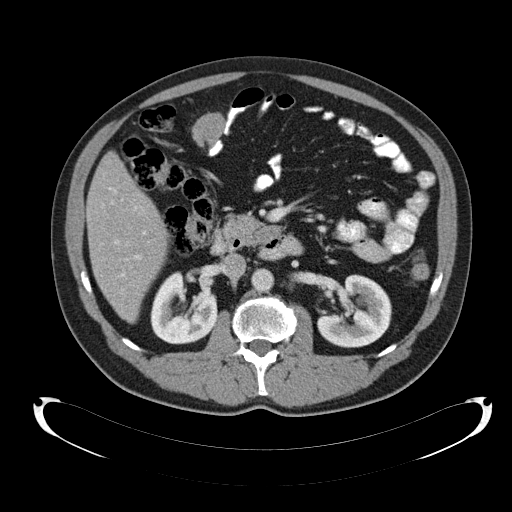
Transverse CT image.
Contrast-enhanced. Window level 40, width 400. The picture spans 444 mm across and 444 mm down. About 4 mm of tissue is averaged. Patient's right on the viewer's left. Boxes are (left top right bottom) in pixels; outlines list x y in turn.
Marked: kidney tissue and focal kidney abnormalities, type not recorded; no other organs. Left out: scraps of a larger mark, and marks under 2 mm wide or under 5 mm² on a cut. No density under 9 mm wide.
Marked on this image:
Right kidney tissue: (149 270 219 346), at the level of its mid portion. Left kidney (316 273 393 349), cut through its mid portion.
No focal abnormality is marked in either kidney on this image.